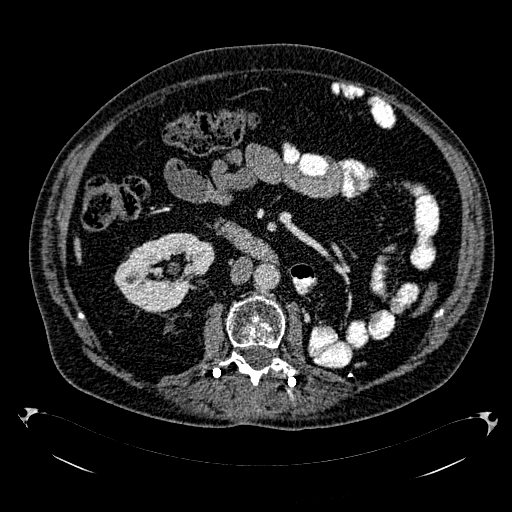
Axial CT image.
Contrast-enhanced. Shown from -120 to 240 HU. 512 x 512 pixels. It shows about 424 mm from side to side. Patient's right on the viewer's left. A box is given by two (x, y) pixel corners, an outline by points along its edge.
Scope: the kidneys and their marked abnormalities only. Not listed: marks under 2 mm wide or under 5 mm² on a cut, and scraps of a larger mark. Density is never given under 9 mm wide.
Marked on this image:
Right kidney (113, 231)-(216, 315). There is no left kidney.
[{"finding": "abnormality", "kidney": "right", "site": "lateral part", "size": "9 x 7 mm", "location": "(125, 274)-(138, 285)"}]